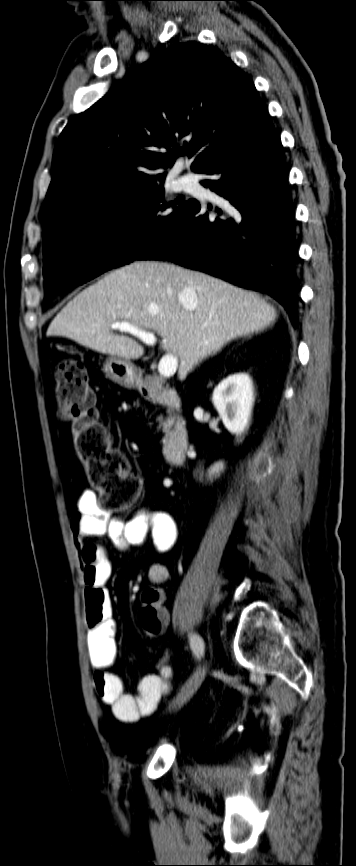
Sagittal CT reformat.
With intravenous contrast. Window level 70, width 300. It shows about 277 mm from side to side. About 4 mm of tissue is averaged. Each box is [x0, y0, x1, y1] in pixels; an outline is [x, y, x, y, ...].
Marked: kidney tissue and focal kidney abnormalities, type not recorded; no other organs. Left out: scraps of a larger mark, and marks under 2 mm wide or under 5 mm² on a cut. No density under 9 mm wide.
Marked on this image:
Right kidney tissue: in two parts, [206, 461, 225, 477] and outline [240, 372, 245, 372, 250, 375, 252, 382, 255, 386, 255, 392, 253, 410, 250, 416, 251, 423, 245, 430, 243, 436, 237, 439, 224, 426, 211, 400, 216, 386, 225, 377, 232, 373].
No abnormality is recorded in the right kidney on this cut.